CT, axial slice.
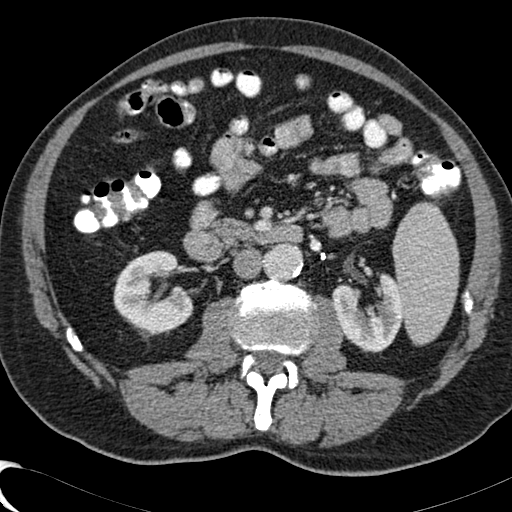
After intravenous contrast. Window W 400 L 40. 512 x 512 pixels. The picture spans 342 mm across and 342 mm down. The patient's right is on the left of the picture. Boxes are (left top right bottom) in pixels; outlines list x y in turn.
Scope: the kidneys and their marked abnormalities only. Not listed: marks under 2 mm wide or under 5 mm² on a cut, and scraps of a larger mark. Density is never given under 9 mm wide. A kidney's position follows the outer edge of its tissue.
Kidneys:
Right kidney tissue: (112 249 195 336), cut through its middle third. Left kidney tissue: (330 273 404 354), cut through its middle third.
Abnormality of the left kidney, at (386 316 395 324); only its edge is cut here.
No focal abnormality is marked in the right kidney on this image.